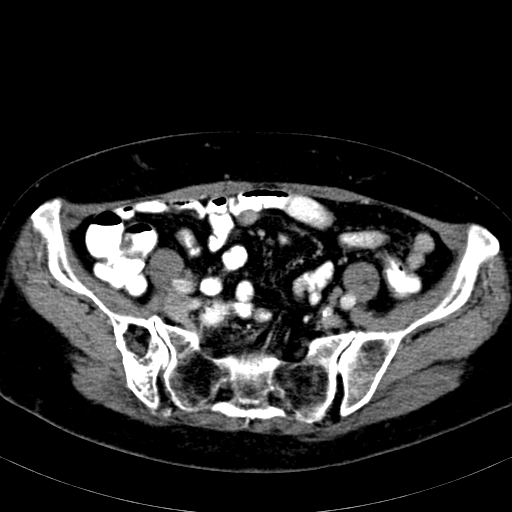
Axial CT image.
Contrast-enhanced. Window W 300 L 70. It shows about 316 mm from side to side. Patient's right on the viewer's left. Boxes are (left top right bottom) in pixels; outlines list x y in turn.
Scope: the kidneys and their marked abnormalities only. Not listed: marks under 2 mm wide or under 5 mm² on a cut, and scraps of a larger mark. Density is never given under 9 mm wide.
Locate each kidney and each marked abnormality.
This slice is roughly 9 cm below the level of the kidneys and shows no kidney.